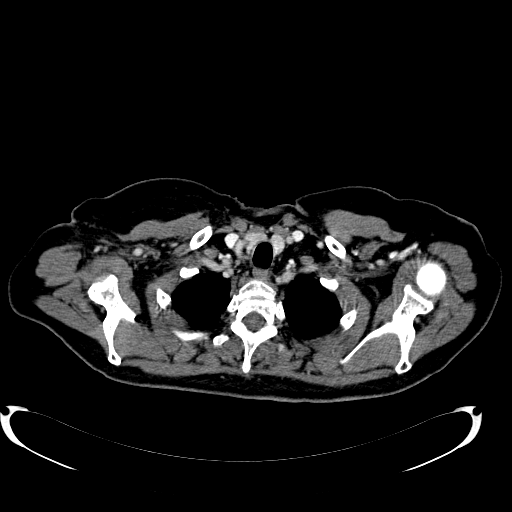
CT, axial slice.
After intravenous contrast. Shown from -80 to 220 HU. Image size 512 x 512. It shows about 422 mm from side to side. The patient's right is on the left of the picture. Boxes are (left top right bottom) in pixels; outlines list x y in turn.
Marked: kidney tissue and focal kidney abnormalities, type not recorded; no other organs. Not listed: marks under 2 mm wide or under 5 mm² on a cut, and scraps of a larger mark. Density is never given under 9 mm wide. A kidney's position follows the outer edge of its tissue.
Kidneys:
This slice is roughly 21 cm above the level of the kidneys and shows no kidney.